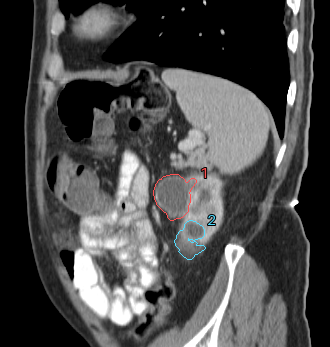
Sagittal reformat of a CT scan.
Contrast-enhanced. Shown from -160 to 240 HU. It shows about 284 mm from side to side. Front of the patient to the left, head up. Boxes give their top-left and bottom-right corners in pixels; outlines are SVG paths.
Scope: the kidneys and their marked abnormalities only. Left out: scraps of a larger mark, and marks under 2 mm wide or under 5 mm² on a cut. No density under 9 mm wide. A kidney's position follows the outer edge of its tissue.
Left kidney tissue: outline M196 175L218 176L222 180V199L225 210L221 227L216 232L213 238L208 242V244L203 247H194V245L187 242L186 238H196L202 236L203 230L195 223H188L184 232L178 233L179 225L181 222L180 218L187 211V204L189 201L188 192L195 182L193 180L186 185L184 181L181 179V176Z.
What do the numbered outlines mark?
1. The left kidney has a focal abnormality of 39 by 34 mm, anterior part, about 20 HU inside, near water density.
2. The left kidney has a focal abnormality of 31 by 24 mm, lower third, attenuation near 25 HU, hypodense to the adjacent parenchyma (95 HU).
Marked but not outlined on the picture:
The left kidney has a focal abnormality of 11 by 9 mm, at x1=199 y1=188 x2=211 y2=203; average density 15 HU, close to water in density, hypodense to the adjacent parenchyma (95 HU).